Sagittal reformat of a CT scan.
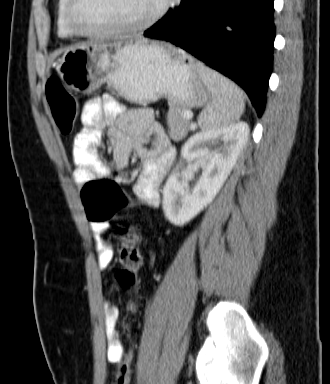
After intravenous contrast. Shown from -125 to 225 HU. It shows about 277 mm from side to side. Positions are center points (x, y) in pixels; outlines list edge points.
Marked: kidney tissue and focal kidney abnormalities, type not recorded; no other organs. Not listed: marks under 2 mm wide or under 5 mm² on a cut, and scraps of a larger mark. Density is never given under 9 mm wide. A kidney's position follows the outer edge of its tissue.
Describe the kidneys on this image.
Left kidney tissue: outline (241, 122) (247, 123) (249, 131) (248, 141) (222, 189) (208, 207) (201, 211) (186, 224) (182, 226) (176, 226) (170, 223) (167, 220) (163, 211) (163, 189) (168, 178) (178, 164) (182, 163) (183, 165) (181, 172) (180, 184) (182, 186) (185, 186) (186, 189) (191, 190) (194, 188) (203, 172) (198, 165) (193, 164) (190, 161) (184, 162) (181, 159) (183, 146) (189, 138) (201, 131) (208, 132) (214, 130) (221, 130) (224, 127) (230, 127) (236, 123).
No focal abnormality is marked in the left kidney on this image.